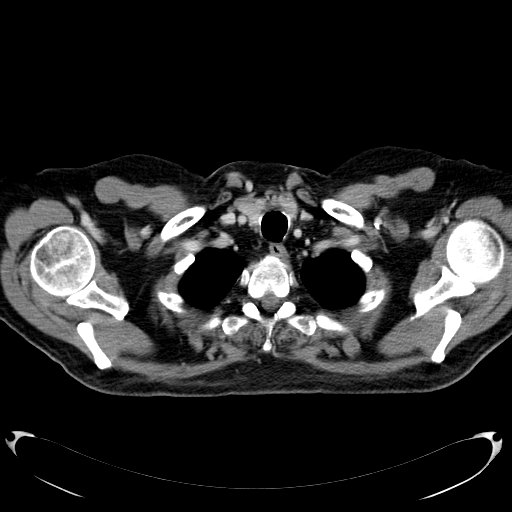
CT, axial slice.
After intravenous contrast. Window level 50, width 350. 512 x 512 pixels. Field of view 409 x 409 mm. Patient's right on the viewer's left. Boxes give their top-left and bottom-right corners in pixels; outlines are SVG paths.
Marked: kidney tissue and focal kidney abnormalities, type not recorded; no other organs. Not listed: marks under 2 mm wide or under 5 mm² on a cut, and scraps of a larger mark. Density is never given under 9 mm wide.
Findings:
No kidney is on this slice, which lies about 24 cm above the level of the kidneys.